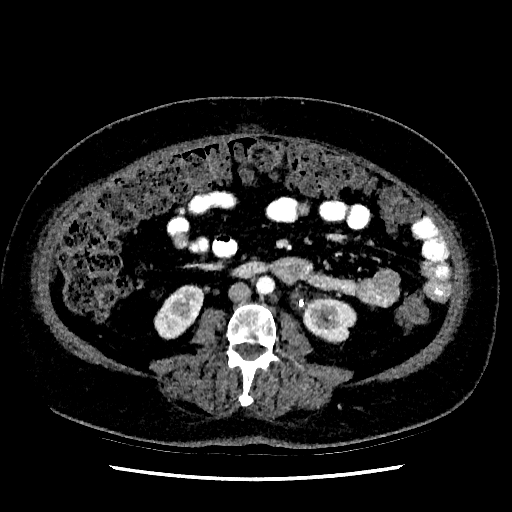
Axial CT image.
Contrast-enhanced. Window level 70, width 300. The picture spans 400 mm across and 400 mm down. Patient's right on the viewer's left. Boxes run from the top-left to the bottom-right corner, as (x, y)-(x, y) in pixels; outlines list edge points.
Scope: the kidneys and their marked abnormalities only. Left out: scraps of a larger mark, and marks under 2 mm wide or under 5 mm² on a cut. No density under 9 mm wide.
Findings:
Right kidney (153, 283)-(207, 341), at the level of its lower pole. Left kidney tissue: (301, 296)-(359, 345), at the level of its lower pole.
No focal abnormality is recorded in either kidney on this cut.